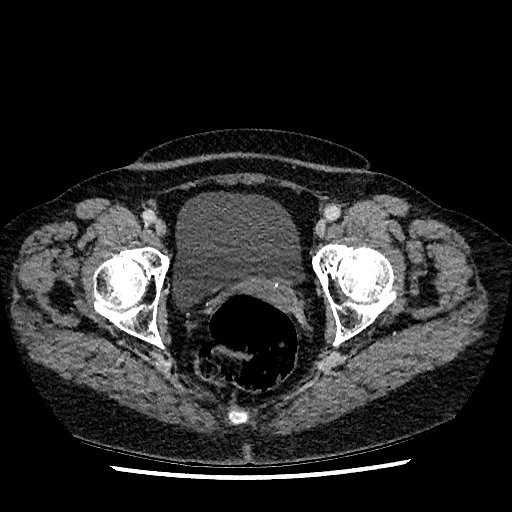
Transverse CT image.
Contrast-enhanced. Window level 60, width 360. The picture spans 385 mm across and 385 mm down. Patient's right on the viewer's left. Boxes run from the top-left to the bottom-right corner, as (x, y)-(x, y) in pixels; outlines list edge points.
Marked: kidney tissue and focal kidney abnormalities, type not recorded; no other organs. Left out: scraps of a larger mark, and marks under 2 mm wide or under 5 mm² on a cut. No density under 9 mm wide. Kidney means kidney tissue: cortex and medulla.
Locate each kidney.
No kidney is on this slice, which lies roughly 17 cm below the level of the kidneys.
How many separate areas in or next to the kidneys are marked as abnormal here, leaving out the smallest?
None.